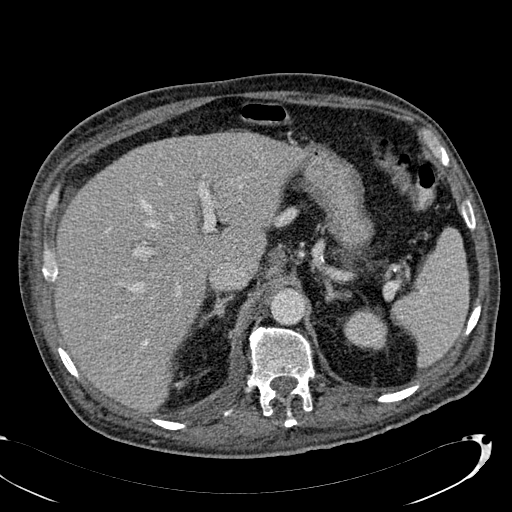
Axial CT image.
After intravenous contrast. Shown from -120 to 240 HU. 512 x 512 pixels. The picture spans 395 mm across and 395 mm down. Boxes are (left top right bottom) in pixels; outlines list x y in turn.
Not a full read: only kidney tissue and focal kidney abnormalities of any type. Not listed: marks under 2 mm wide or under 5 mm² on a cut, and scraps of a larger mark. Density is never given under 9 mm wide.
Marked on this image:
The right kidney ends at about this level. The left renal parenchyma is at (341 308 390 352); the slice crosses its upper third.
No focal abnormality is marked in the left kidney on this image.